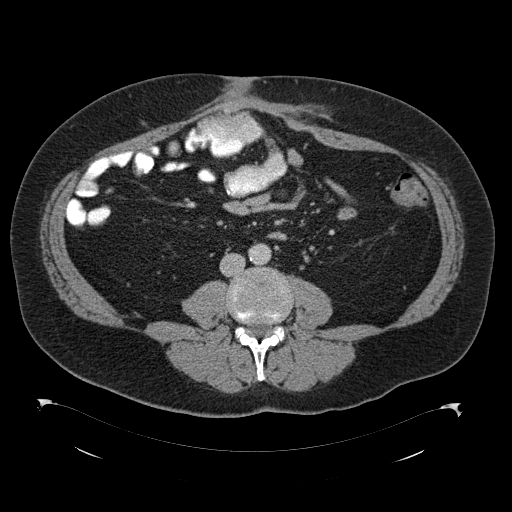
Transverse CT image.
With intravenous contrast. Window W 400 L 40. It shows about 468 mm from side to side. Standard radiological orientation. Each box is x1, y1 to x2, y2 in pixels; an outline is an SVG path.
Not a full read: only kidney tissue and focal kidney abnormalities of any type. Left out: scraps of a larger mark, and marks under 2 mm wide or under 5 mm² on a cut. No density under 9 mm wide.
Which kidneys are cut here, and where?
The slice lies below the level of the kidneys, by less than 3 cm; no kidney tissue is cut.
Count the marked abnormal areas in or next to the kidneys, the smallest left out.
None.